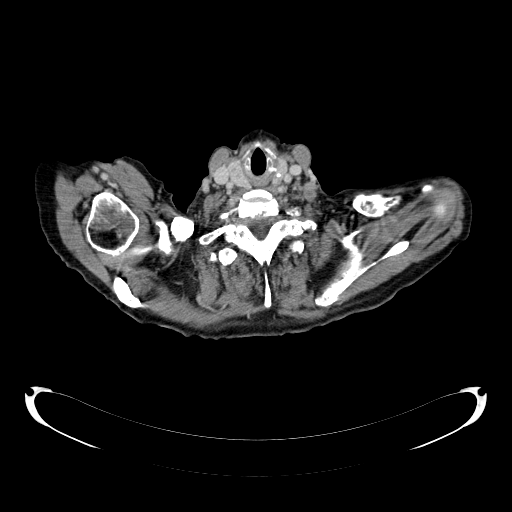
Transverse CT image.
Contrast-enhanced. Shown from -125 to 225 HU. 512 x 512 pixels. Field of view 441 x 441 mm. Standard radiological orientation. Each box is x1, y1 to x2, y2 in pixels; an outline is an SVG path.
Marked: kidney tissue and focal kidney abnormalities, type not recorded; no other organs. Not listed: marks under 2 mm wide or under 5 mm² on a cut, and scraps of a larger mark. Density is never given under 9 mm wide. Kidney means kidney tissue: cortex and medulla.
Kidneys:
The slice lies above the level of the kidneys, by about 23 cm; no kidney tissue is cut.